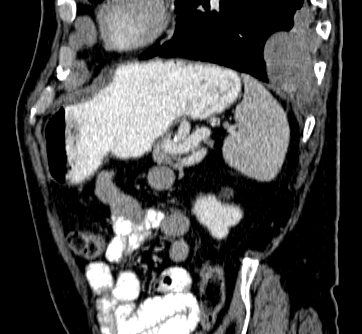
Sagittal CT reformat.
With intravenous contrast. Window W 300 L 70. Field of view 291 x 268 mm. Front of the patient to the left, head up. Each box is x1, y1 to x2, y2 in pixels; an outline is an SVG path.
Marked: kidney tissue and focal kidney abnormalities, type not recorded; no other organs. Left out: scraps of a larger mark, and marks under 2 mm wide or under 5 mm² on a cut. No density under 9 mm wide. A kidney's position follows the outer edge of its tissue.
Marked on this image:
Left kidney x1=190 y1=191 x2=245 y2=241.
The left kidney shows no marked focal abnormality here.